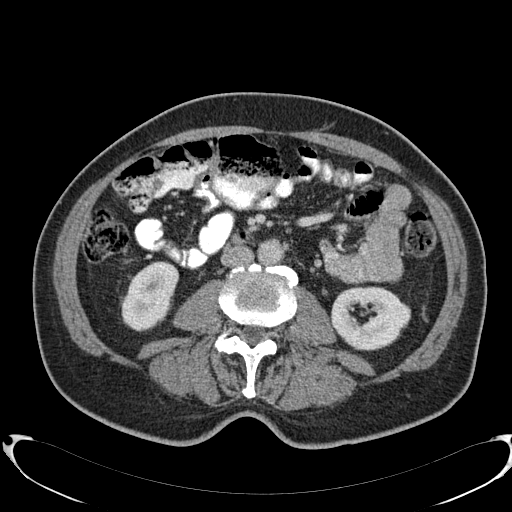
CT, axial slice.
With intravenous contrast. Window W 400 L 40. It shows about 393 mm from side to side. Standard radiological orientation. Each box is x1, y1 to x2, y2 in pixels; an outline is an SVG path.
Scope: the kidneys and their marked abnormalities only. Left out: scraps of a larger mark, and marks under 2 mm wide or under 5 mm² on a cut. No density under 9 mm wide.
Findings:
Right kidney tissue: outline M154 263L172 264L178 272V281L175 289L173 290L171 300L169 301V309L165 317L155 326L148 328L147 330H134L132 327L125 323L124 318L122 317V304L124 303L125 297L128 295L129 287L134 277L139 272L148 267L150 264Z, at the level of its lower pole. Left kidney tissue: outline M371 287L386 289L389 292L395 294L408 307L410 311V318L409 322L401 329L400 334L396 338V340L393 341L391 344L387 345L386 347L369 350L357 349L347 343L344 338L337 332L334 324L332 323V307L334 306L336 298L341 293L349 289Z.
No focal abnormality is recorded in either kidney on this cut.